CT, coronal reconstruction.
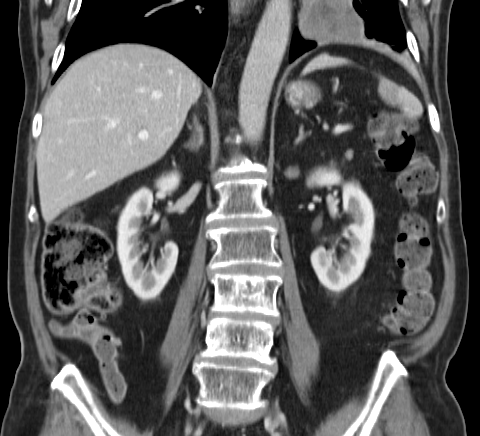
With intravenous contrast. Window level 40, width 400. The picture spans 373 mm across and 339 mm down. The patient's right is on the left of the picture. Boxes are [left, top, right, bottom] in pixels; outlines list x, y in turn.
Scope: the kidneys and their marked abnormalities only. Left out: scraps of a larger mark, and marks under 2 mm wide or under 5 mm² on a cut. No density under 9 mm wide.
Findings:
Right kidney tissue: in two parts, outline [142, 187, 150, 189, 153, 195, 152, 208, 144, 218, 139, 235, 139, 237, 142, 243, 139, 247, 138, 251, 143, 266, 146, 269, 149, 270, 157, 261, 159, 255, 163, 250, 162, 247, 166, 243, 174, 242, 178, 247, 178, 257, 175, 269, 171, 277, 162, 291, 155, 299, 151, 301, 144, 301, 139, 299, 127, 284, 119, 262, 117, 244, 118, 223, 121, 213, 124, 210, 128, 199] and outline [167, 174, 178, 175, 181, 178, 179, 186, 172, 191, 158, 190, 155, 187, 157, 181, 159, 178]. Left kidney tissue: [306, 166, 377, 295].
No abnormality is recorded in either kidney on this cut.